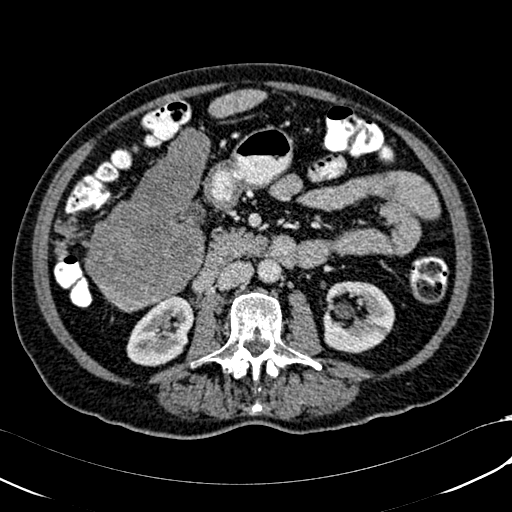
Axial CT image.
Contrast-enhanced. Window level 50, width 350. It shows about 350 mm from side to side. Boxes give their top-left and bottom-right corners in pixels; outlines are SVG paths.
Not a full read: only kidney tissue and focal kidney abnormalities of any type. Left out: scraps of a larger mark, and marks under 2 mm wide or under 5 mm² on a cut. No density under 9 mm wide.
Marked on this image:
Right kidney x1=125 y1=295 x2=196 y2=368. The left renal parenchyma is at x1=323 y1=280 x2=397 y2=353.
No abnormality is recorded in either kidney on this cut.